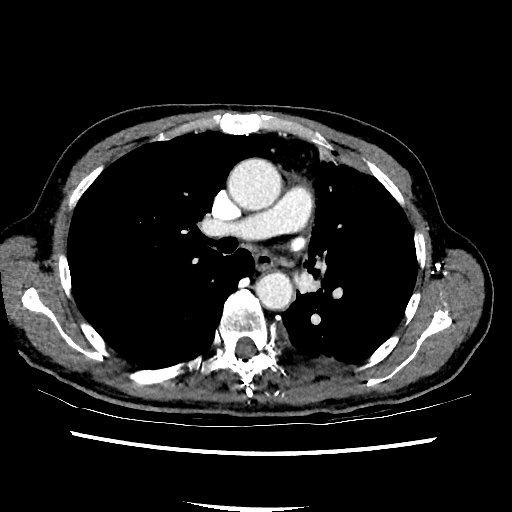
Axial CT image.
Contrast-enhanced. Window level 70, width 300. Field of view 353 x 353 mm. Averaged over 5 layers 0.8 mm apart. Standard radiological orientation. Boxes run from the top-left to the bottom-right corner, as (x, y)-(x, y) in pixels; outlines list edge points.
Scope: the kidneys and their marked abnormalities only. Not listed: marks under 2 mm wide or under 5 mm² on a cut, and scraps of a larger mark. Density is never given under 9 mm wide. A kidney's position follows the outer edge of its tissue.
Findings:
This slice is roughly 14 cm above the level of the kidneys and shows no kidney.